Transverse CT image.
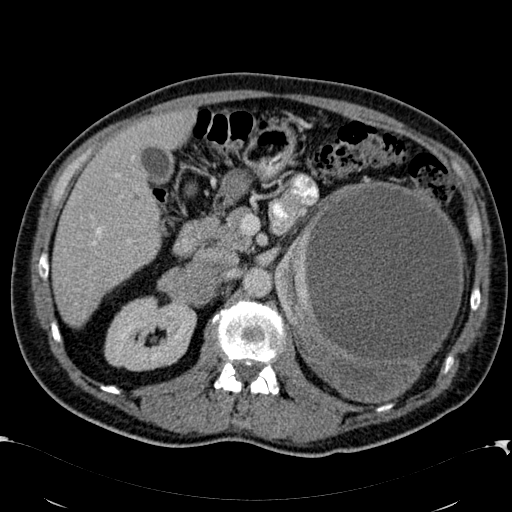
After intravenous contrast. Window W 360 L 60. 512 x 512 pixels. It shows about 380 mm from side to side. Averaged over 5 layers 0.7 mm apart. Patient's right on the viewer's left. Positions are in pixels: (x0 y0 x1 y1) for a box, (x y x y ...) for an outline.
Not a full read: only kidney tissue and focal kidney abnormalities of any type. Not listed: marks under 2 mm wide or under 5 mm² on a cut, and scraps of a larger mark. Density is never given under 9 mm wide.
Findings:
Right kidney tissue: (105 296 199 373). Left kidney tissue: outline (323 202 323 207 307 238 306 267 307 288 312 312 316 322 325 335 339 348 355 355 371 358 391 359 413 357 421 355 437 348 432 360 413 385 405 393 395 399 387 400 382 403 359 402 355 399 344 396 341 393 344 393 344 392 309 370 304 365 300 357 297 346 289 328 286 315 284 314 282 305 279 302 275 283 275 271 292 246 303 223 309 214).
The left kidney has a focal abnormality of 137 x 124 mm, outline (361 183 391 183 417 191 429 200 431 200 451 222 453 228 454 226 455 236 455 237 457 235 457 241 461 246 463 258 463 284 460 305 457 309 456 317 454 318 453 323 438 347 422 355 406 358 379 359 348 353 338 348 330 341 325 336 314 319 307 289 307 237 323 206 324 201 345 187); about 15 HU inside, near water density, darker than the nearby kidney tissue (about 55 HU).
No focal abnormality is recorded in the right kidney on this cut.